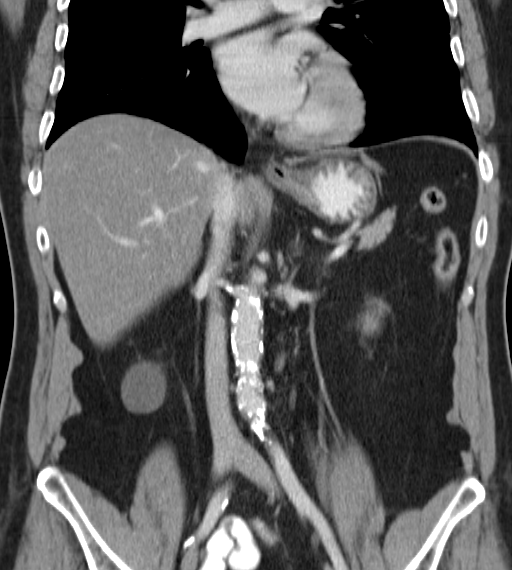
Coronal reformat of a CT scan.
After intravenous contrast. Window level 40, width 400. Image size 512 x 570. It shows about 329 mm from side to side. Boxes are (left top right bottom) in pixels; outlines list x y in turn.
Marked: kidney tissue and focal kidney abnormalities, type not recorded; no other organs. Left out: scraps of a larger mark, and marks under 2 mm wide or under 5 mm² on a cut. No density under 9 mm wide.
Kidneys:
No right kidney tissue is outlined on this cut, only the lesion. Left kidney (363 313 377 330).
3.4 x 2.9 cm lesion of the right kidney, at (120 361 166 414); mean about 10 HU, close to water in density.
The left kidney shows no marked lesion here.